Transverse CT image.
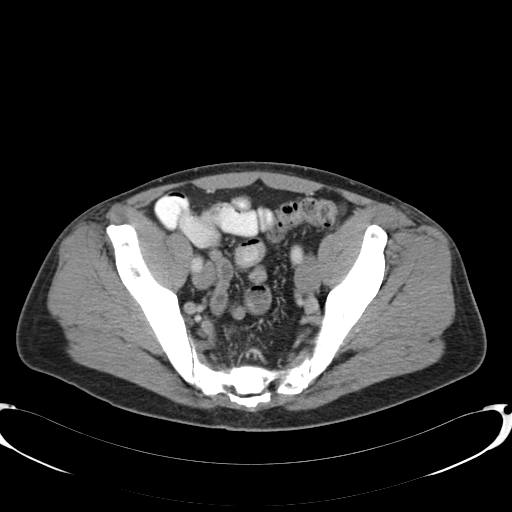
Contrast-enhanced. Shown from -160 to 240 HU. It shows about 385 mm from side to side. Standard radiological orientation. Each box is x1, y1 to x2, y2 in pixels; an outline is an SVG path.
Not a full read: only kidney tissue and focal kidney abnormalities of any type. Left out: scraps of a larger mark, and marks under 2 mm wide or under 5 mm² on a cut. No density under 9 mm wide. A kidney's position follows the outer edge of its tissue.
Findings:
No kidney is on this slice, which lies roughly 10 cm below the level of the kidneys.